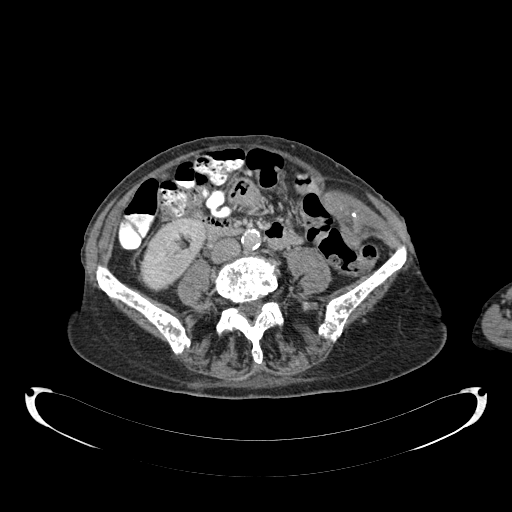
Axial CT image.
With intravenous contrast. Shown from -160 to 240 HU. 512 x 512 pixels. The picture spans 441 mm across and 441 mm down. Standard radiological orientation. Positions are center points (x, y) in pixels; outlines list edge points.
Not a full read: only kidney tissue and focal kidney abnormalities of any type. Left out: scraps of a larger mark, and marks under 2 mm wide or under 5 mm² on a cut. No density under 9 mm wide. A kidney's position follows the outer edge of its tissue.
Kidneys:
Right kidney tissue: outline (178, 219) (199, 220) (204, 226) (206, 231) (206, 238) (202, 244) (201, 250) (195, 255) (196, 256) (192, 264) (184, 273) (167, 288) (157, 291) (151, 290) (143, 282) (141, 262) (144, 258) (151, 239) (156, 233) (167, 224). No left kidney on this image.
The right kidney shows no marked lesion here.